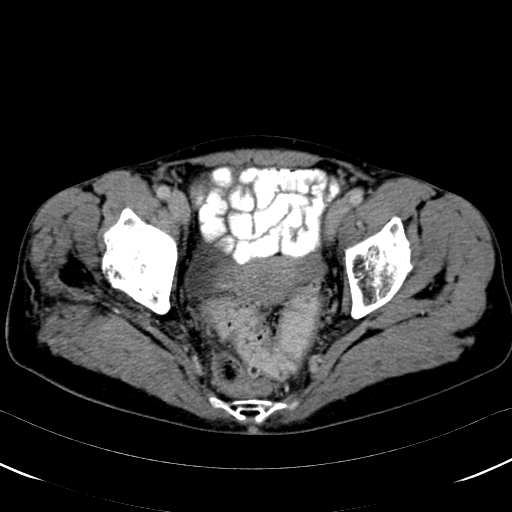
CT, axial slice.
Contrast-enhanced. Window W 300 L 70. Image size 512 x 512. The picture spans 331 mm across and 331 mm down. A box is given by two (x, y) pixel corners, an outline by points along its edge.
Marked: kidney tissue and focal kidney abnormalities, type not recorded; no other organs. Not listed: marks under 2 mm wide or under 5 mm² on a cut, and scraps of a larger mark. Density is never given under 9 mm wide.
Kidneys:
The slice lies below the level of the kidneys, by about 8 cm; no kidney tissue is cut.